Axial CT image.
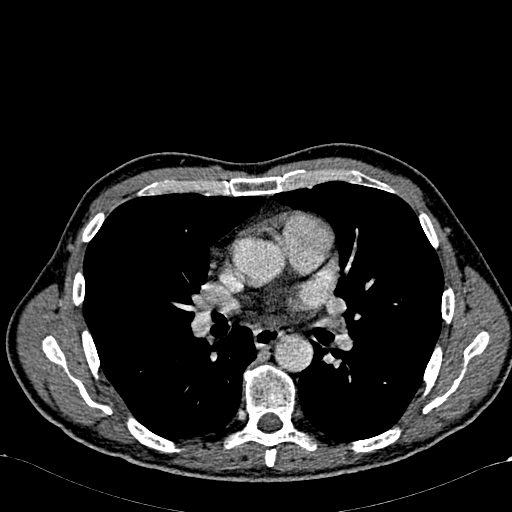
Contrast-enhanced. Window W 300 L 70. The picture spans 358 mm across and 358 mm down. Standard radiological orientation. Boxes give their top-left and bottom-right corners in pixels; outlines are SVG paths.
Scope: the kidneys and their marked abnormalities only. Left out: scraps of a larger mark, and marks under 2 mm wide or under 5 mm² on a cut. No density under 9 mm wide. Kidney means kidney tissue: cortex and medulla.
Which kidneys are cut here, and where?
This slice is roughly 14 cm above the level of the kidney and shows no kidney.
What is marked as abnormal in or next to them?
None.